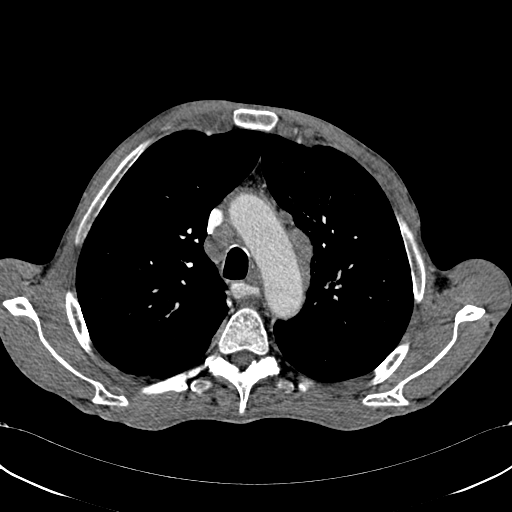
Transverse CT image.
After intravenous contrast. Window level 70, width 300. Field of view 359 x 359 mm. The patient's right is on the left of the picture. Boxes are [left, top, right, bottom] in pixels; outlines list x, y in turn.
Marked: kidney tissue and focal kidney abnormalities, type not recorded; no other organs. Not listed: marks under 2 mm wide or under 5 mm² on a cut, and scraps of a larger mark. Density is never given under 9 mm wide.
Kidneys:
No kidney is on this slice, which lies roughly 23 cm above the level of the kidney.